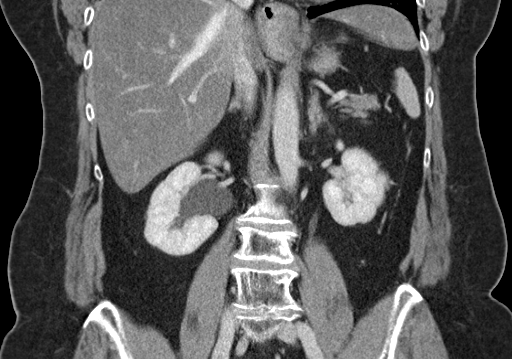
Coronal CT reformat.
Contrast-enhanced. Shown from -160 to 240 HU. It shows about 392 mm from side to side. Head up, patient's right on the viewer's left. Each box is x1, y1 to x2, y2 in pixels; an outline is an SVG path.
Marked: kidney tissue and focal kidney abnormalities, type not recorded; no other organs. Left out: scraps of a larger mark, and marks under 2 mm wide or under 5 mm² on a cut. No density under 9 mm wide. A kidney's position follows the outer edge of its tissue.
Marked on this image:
Right kidney tissue: in two parts, outline M185 162L195 163L199 167L200 174L189 190L184 192L180 197L174 212L176 217L173 219L172 225L174 227L183 228L192 219V216L195 215L211 216L217 221V226L211 235L193 252L184 255H172L166 253L157 245L151 244L147 241L146 222L151 197L155 190L172 171Z and x1=208 y1=152 x2=224 y2=165. Left kidney tissue: outline M350 149L363 150L385 172L384 197L377 206L375 215L369 221L361 222L356 225H342L331 214L324 198V191L325 184L328 181L341 180L346 176V171L342 162V157Z.
No lesion is recorded in either kidney on this cut.